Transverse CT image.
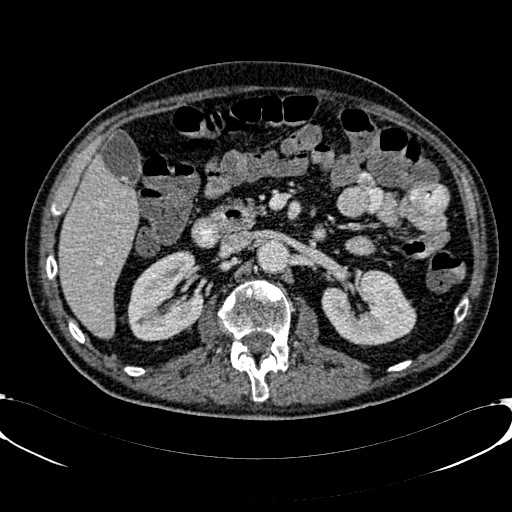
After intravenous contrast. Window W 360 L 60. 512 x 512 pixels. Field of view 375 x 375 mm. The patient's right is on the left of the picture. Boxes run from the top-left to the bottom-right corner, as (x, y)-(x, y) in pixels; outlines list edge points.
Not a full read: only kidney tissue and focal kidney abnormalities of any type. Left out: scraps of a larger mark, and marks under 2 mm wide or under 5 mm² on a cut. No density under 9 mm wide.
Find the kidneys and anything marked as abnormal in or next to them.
Right kidney (127, 250)-(205, 343), cut through its interpolar region. Left kidney (320, 270)-(417, 346); the slice crosses its interpolar region.
0.8 x 0.5 cm lesion of the right kidney, posterolateral part, at (134, 316)-(146, 326).
No focal abnormality is marked in the left kidney on this image.